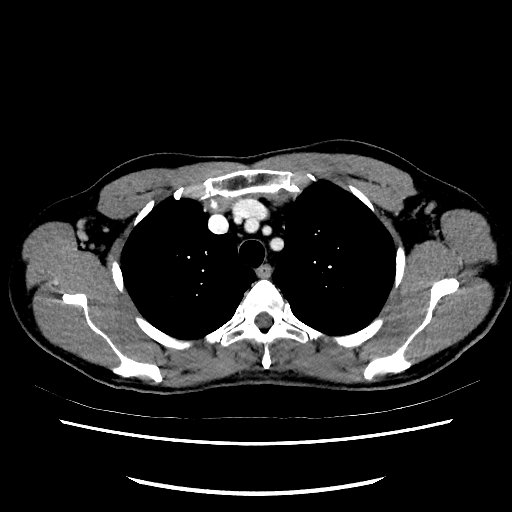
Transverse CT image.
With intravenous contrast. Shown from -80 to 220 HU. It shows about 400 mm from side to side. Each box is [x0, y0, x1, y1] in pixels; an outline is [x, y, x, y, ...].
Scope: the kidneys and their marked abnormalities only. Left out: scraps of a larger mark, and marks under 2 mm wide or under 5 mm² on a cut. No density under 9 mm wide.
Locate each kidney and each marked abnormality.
No kidney is on this slice, which lies roughly 23 cm above the level of the kidneys.